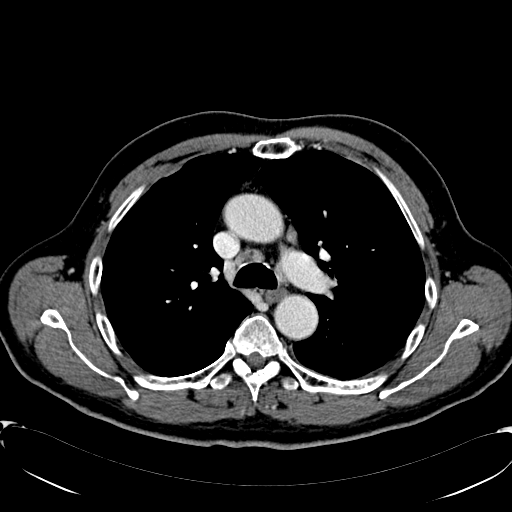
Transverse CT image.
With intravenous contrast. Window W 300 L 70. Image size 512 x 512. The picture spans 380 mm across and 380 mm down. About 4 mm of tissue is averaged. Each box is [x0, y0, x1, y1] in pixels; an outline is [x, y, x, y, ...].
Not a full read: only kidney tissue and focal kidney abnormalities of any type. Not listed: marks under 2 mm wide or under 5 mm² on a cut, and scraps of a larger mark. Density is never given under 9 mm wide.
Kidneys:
No kidney is on this slice, which lies roughly 17 cm above the level of the kidney.